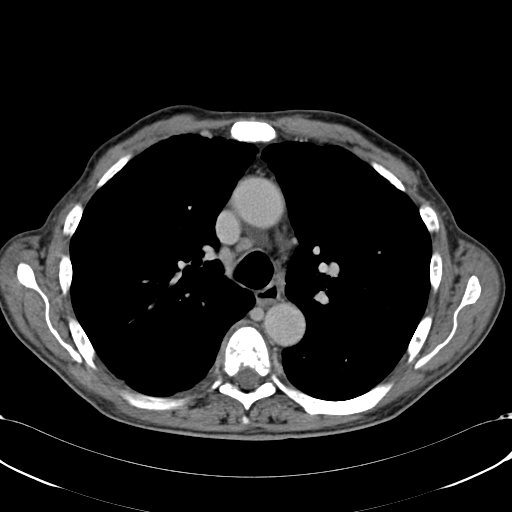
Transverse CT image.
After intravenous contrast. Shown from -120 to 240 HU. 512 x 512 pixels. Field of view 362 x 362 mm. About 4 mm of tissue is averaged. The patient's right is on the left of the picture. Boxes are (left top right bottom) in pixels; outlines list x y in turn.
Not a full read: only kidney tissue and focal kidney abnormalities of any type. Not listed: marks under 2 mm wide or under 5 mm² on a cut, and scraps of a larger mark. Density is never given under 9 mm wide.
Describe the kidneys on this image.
No kidney is on this slice, which lies about 18 cm above the level of the kidneys.